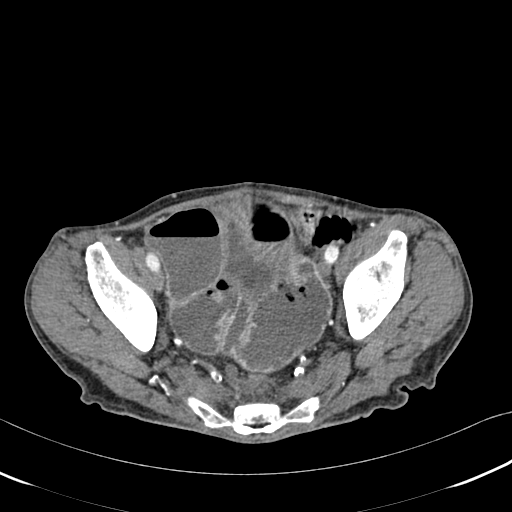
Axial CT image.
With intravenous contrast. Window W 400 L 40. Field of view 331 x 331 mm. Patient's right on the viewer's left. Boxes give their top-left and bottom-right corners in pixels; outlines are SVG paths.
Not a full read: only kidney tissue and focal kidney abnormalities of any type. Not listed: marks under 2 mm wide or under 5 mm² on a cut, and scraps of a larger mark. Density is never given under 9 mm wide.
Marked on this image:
No kidney is on this slice, which lies roughly 15 cm below the level of the kidneys.